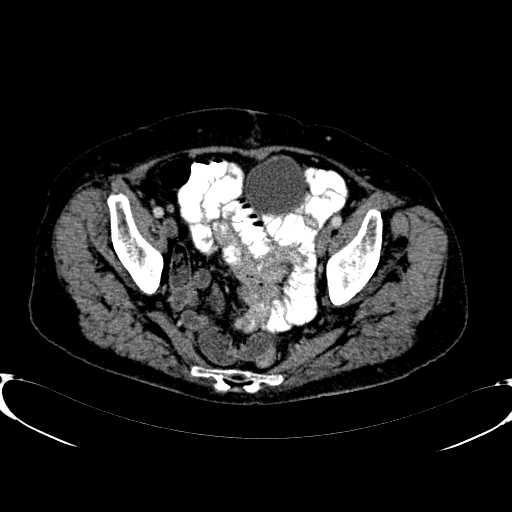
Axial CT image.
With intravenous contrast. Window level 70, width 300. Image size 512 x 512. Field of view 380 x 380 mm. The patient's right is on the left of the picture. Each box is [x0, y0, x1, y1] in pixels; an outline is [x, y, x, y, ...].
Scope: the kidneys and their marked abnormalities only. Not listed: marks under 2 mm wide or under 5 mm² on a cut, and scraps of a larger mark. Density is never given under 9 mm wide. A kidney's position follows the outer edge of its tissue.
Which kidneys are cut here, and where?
This slice is roughly 9 cm below the level of the kidney and shows no kidney.
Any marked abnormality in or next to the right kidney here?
No.
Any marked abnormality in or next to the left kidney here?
No.